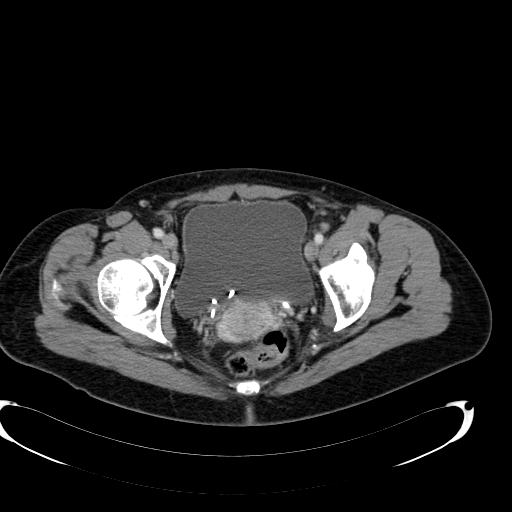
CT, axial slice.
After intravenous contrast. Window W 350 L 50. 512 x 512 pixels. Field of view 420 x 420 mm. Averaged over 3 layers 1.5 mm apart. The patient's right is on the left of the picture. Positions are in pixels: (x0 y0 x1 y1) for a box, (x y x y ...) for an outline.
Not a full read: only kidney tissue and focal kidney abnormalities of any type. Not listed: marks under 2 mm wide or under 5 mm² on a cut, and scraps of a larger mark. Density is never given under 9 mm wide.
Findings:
No kidney is on this slice, which lies about 17 cm below the level of the kidneys.